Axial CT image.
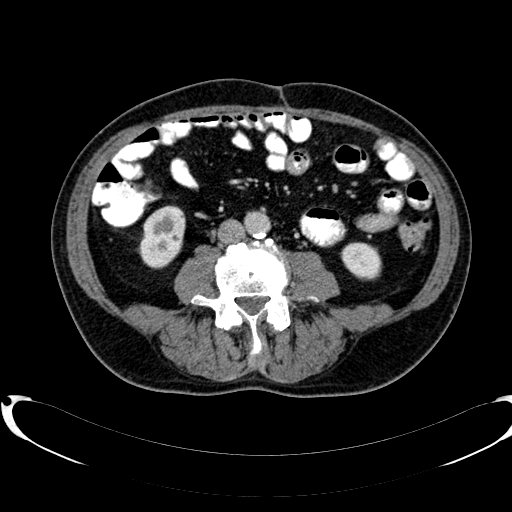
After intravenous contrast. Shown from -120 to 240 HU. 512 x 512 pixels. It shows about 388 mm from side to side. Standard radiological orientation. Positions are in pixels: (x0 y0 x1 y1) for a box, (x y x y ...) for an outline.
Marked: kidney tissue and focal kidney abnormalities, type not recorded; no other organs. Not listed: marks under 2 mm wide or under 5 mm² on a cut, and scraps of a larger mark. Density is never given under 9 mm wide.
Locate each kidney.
Right kidney tissue: outline (166 206 178 207 180 210 182 210 186 218 185 234 183 235 182 245 178 255 164 268 152 268 144 263 143 257 141 256 140 247 141 241 143 240 143 229 146 220 149 218 149 216 153 212), at the level of its lower third. Left kidney tissue: outline (350 243 366 243 376 248 381 257 381 273 379 277 375 280 362 280 361 278 356 277 354 274 348 271 342 260 342 251 343 248), at the level of its lower third.
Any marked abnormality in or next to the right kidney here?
Yes. Focal abnormality of the right kidney, at (171 234 179 242); under 5 mm on this cut.
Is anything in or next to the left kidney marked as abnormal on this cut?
None to list on this cut.